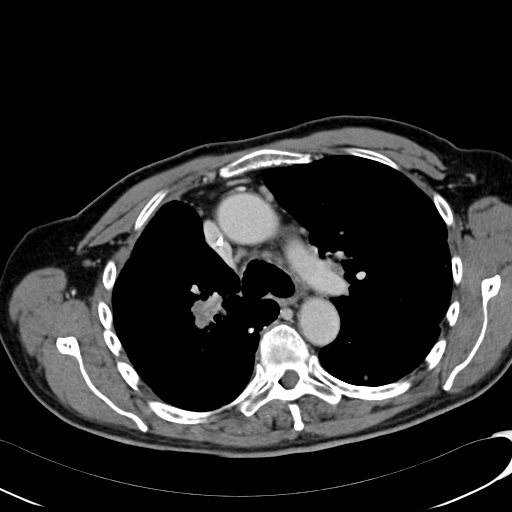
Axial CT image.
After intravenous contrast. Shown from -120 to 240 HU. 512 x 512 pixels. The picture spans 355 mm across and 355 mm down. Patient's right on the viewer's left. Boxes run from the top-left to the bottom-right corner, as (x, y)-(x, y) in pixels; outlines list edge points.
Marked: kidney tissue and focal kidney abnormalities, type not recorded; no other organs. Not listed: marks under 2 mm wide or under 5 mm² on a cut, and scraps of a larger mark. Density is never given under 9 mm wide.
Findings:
No kidney is on this slice, which lies roughly 17 cm above the level of the kidneys.